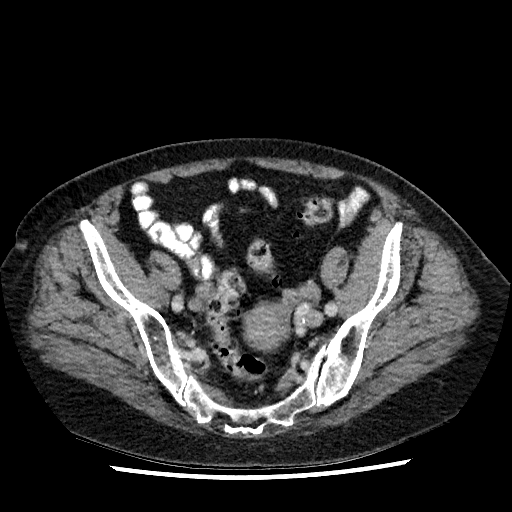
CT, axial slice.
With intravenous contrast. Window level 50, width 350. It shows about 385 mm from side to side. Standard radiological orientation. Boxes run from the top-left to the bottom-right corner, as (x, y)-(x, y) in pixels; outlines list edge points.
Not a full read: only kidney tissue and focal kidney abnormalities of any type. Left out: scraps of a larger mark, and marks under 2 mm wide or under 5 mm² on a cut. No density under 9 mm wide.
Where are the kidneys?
The slice lies below the level of the kidneys, by about 11 cm; no kidney tissue is cut.
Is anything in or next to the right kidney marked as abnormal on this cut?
No.
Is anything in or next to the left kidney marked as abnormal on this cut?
No.